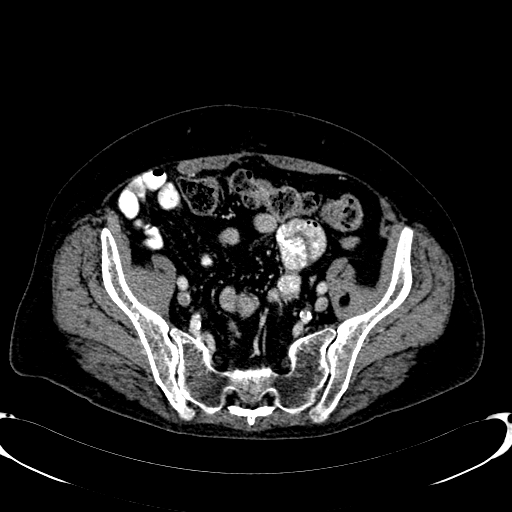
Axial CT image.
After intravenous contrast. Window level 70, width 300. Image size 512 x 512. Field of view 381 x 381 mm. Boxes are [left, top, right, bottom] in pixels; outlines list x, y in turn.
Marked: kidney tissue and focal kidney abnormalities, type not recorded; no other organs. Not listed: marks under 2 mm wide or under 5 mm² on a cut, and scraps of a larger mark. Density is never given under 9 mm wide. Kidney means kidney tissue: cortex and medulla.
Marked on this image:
This slice is about 6 cm below the level of the kidney and shows no kidney.